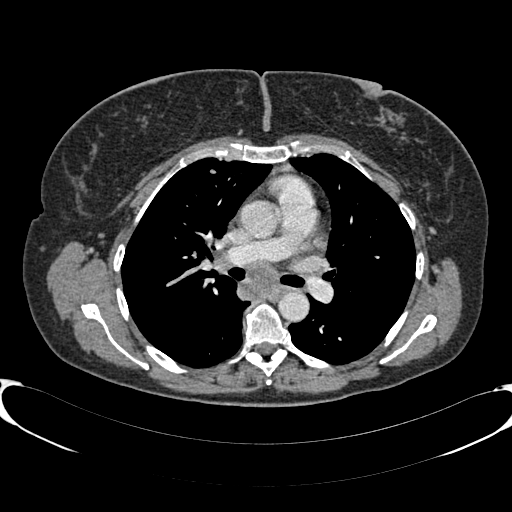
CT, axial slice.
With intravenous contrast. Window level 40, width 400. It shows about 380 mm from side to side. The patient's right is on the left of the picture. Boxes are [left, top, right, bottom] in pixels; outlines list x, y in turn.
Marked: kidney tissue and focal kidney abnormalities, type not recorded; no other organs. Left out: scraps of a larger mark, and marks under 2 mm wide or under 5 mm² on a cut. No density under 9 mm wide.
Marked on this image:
This slice is about 11 cm above the level of the kidneys and shows no kidney.